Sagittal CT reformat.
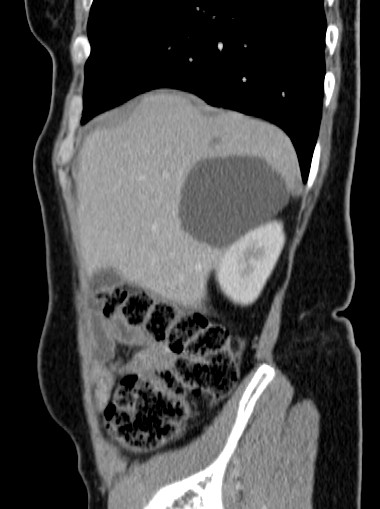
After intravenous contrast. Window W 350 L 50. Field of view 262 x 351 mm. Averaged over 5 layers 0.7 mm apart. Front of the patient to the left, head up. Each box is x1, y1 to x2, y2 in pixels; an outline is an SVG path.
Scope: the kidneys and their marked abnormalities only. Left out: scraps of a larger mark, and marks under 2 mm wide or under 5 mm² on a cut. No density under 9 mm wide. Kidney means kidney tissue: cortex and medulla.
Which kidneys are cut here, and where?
Right kidney x1=214 y1=220 x2=286 y2=306.
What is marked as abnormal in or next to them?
No focal abnormality is marked in the right kidney on this image.